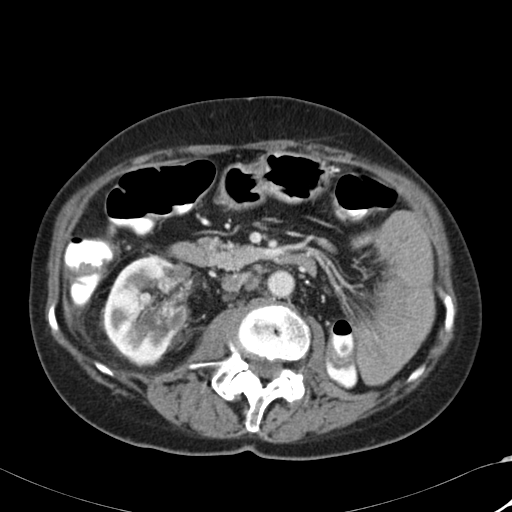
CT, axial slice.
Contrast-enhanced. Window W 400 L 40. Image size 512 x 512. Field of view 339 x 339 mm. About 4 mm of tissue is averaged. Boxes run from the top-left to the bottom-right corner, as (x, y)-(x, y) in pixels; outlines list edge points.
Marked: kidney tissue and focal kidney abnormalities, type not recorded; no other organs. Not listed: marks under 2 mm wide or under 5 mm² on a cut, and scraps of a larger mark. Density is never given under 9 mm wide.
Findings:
Right kidney tissue: outline (150, 257) (158, 257) (161, 259) (168, 260) (174, 266) (176, 264) (185, 265) (189, 267) (191, 272) (189, 279) (180, 282) (180, 284) (177, 285) (174, 290) (157, 291) (155, 288) (152, 287) (146, 289) (143, 292) (151, 296) (154, 296) (155, 300) (153, 305) (151, 301) (150, 304) (145, 308) (147, 311) (142, 312) (145, 312) (145, 314) (160, 314) (166, 312) (165, 308) (186, 307) (186, 324) (184, 322) (181, 328) (182, 341) (177, 346) (169, 352) (162, 354) (155, 361) (147, 364) (139, 364) (122, 353) (111, 340) (111, 338) (108, 336) (105, 328) (105, 311) (111, 288) (119, 274) (132, 264), at the level of its middle third. The left renal fossa holds no kidney.
No focal abnormality is marked in the right kidney on this image.